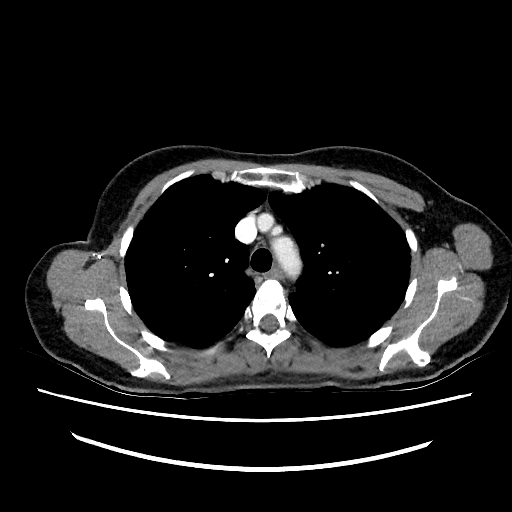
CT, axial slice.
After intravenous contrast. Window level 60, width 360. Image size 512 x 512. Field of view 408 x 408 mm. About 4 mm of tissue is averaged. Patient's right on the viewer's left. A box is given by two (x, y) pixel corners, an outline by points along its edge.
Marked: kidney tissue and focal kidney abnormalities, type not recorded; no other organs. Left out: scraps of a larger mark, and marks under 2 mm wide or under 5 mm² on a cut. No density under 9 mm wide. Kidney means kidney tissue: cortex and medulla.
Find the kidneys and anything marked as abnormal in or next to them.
No kidney is on this slice, which lies about 20 cm above the level of the kidneys.